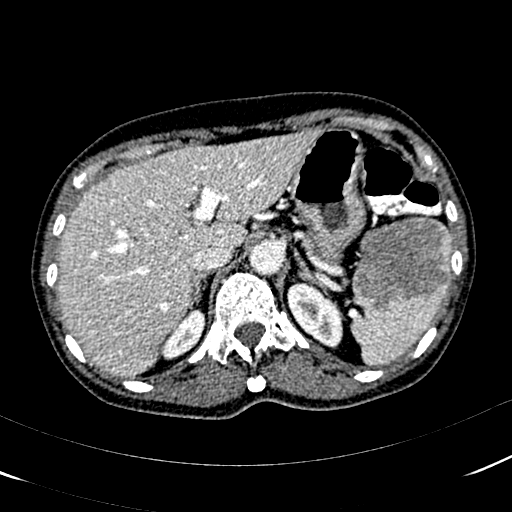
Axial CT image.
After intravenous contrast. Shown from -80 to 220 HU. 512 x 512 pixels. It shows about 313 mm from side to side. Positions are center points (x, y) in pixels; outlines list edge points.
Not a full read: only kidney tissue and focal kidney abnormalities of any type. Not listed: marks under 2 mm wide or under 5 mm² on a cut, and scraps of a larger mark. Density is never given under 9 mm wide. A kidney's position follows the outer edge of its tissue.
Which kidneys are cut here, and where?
Right kidney tissue: outline (194, 312) (199, 312) (203, 318) (201, 335) (198, 341) (194, 346) (183, 354) (177, 355) (176, 356) (177, 357) (173, 356) (166, 357) (164, 355) (164, 348) (170, 336) (174, 330) (188, 316); the slice crosses its upper pole. Left kidney tissue: outline (294, 285) (312, 286) (313, 288) (316, 288) (318, 291) (321, 291) (331, 301) (334, 301) (335, 305) (340, 311) (340, 315) (342, 316) (342, 339) (340, 340) (339, 344) (335, 347) (329, 347) (328, 345) (321, 344) (315, 337) (312, 337) (307, 330) (304, 330) (304, 328) (296, 321) (296, 318) (294, 317) (293, 312) (289, 307) (288, 301) (289, 290) (291, 289) (291, 286), at the level of its upper pole.
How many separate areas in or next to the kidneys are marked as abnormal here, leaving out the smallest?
None.
No focal abnormality is recorded in either kidney on this cut.